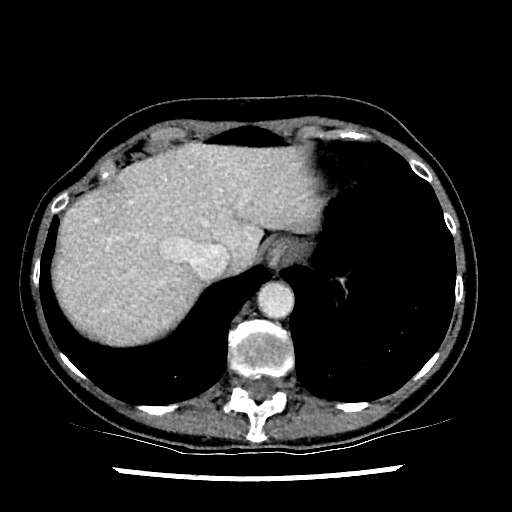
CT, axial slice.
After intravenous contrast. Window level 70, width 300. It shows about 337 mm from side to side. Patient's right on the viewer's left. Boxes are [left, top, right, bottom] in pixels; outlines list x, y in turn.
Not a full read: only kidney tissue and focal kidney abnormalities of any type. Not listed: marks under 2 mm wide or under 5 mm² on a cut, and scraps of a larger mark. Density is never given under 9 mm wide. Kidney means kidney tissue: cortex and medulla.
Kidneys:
No kidney is on this slice, which lies less than 3 cm above the level of the kidneys.